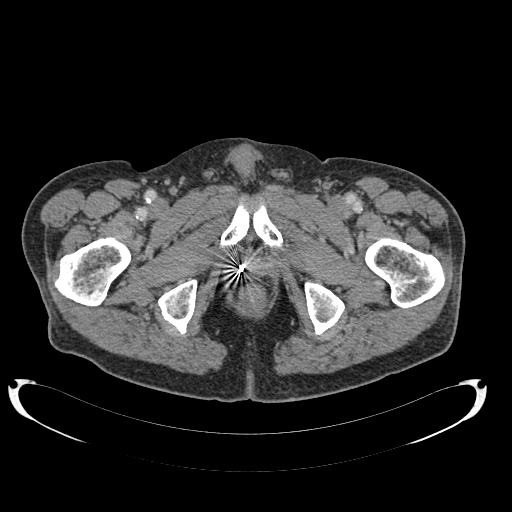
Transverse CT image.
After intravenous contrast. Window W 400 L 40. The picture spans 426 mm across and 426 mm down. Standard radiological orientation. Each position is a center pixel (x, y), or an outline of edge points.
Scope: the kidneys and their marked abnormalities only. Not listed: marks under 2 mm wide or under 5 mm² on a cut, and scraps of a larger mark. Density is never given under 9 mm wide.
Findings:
The slice lies below the level of the kidneys, by about 20 cm; no kidney tissue is cut.